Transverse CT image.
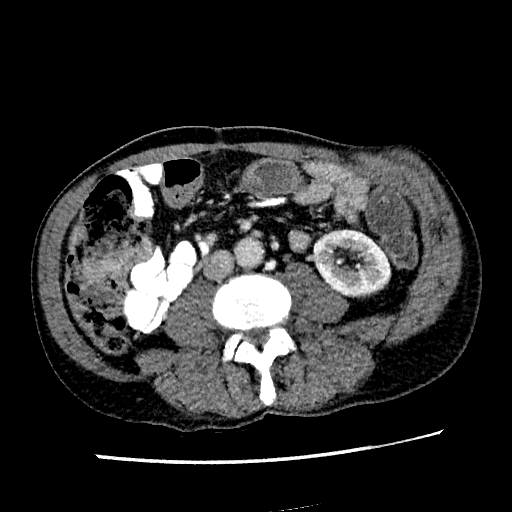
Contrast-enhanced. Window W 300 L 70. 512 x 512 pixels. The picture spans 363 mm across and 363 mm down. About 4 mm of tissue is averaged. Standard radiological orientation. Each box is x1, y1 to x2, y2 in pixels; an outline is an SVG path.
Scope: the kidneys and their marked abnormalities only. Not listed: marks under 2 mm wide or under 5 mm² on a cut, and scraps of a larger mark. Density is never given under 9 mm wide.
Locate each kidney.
No right kidney on this image. Left kidney x1=312 y1=228 x2=393 y2=300, cut through its lower pole.
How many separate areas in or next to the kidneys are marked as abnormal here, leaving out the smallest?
None.
No focal abnormality is marked in the left kidney on this image.